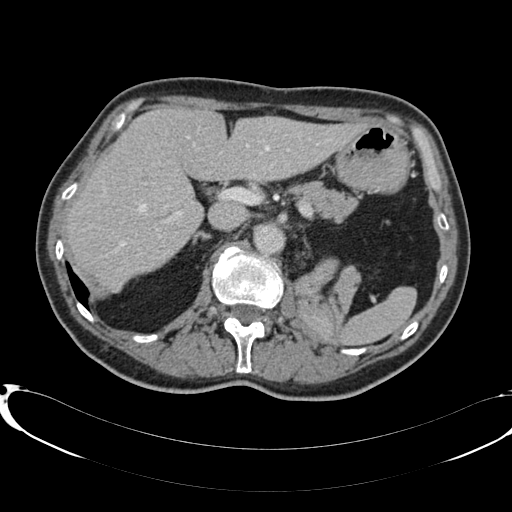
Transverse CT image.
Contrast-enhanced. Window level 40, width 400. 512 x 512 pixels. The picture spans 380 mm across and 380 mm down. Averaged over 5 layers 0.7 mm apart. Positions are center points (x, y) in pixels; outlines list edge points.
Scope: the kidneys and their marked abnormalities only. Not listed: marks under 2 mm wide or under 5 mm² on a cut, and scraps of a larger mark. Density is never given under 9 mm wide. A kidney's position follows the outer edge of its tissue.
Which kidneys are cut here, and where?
This slice is less than 3 cm above the level of the kidney and shows no kidney.
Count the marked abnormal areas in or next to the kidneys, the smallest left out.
None.